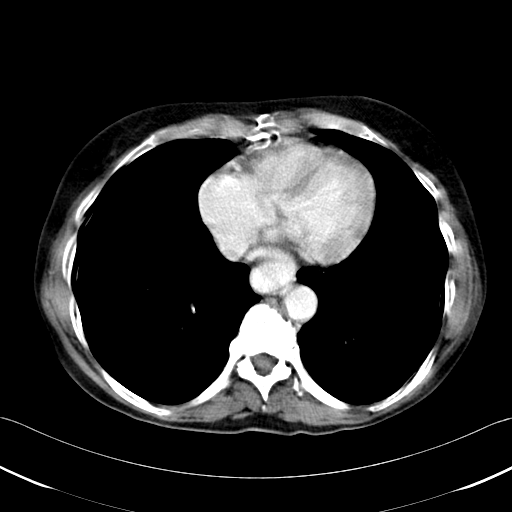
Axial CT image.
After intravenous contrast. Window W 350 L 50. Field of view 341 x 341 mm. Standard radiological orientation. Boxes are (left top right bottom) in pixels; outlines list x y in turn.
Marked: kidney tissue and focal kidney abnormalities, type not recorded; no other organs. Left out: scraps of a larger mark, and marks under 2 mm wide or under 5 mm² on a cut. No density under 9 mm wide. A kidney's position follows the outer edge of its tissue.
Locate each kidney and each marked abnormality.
No kidney is on this slice, which lies roughly 6 cm above the level of the kidneys.